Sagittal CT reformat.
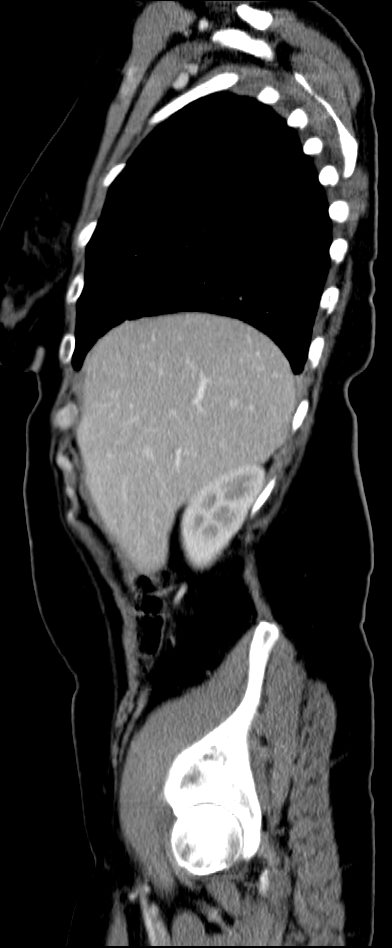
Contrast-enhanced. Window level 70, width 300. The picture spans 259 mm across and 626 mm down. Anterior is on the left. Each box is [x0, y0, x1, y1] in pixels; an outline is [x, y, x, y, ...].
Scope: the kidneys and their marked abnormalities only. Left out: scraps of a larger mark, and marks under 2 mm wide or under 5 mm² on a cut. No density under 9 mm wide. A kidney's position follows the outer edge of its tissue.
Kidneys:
The right renal parenchyma is at [179, 464, 267, 570].
No lesion is recorded in the right kidney on this cut.